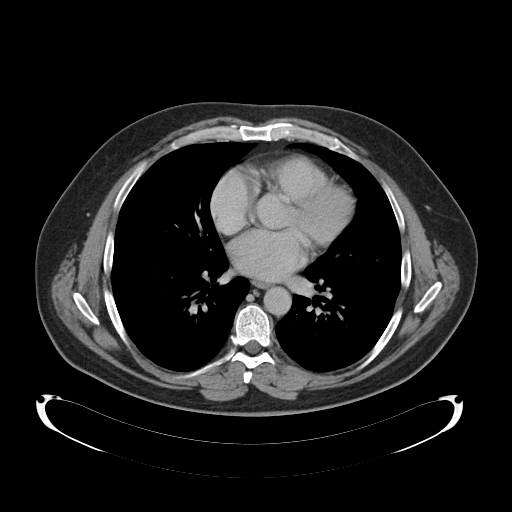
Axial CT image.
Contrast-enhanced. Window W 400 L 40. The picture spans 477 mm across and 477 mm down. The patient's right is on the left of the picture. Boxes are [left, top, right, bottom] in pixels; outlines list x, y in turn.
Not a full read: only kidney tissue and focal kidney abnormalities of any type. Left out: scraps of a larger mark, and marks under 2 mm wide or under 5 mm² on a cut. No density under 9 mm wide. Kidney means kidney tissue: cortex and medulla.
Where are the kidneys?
This slice is roughly 12 cm above the level of the kidneys and shows no kidney.
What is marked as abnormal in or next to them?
None.